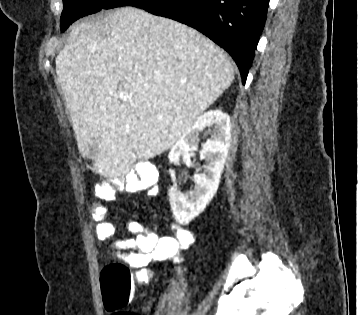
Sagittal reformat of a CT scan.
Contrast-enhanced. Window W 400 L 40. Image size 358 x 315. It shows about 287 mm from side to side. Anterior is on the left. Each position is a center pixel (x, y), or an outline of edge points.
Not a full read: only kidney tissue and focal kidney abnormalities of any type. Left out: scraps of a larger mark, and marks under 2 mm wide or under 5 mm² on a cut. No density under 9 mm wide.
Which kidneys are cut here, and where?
Right kidney tissue: outline (212, 109) (223, 114) (229, 114) (231, 122) (230, 144) (218, 189) (214, 197) (195, 218) (188, 223) (180, 224) (173, 215) (172, 206) (169, 201) (169, 191) (174, 186) (182, 192) (186, 191) (191, 185) (195, 174) (200, 173) (203, 170) (205, 163) (198, 157) (197, 153) (193, 152) (188, 152) (179, 160) (179, 162) (176, 165) (170, 161) (168, 155) (176, 142) (182, 137) (187, 130) (201, 116).
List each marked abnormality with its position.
No focal abnormality is marked in the right kidney on this image.